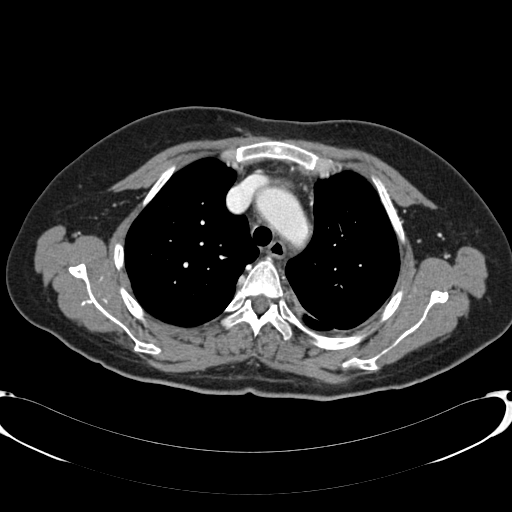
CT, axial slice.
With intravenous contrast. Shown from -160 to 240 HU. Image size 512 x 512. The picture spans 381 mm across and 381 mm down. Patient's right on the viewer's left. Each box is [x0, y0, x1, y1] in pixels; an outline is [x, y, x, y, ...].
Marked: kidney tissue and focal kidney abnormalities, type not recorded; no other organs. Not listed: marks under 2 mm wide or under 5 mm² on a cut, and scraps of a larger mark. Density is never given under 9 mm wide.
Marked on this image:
The slice lies above the level of the kidneys, by about 16 cm; no kidney tissue is cut.